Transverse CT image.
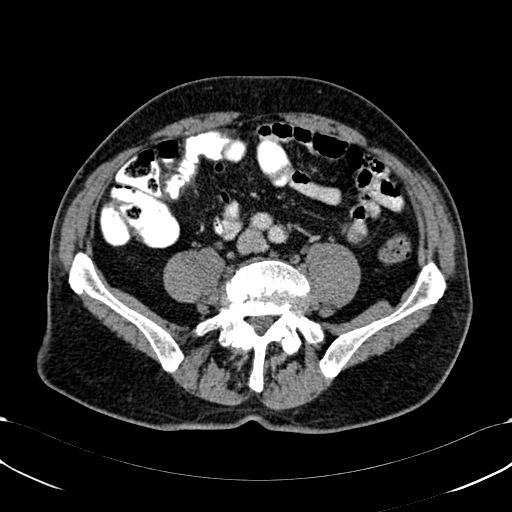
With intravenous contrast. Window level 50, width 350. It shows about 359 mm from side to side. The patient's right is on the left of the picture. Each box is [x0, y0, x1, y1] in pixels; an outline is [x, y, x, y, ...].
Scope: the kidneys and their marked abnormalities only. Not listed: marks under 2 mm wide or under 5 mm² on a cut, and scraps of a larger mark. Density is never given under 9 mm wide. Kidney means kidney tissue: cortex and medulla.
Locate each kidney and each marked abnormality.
The slice lies below the level of the kidneys, by about 3 cm; no kidney tissue is cut.